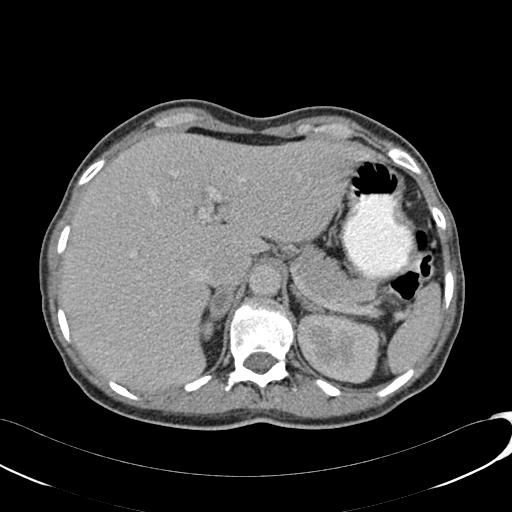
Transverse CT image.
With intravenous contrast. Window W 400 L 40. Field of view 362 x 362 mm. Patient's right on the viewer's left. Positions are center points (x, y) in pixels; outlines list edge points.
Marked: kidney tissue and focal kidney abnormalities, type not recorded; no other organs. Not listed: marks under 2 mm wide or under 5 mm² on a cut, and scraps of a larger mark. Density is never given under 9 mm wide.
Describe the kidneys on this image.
The right renal parenchyma is at center (208, 330). Left kidney tissue: outline (313, 315) (326, 316) (344, 322) (358, 323) (375, 330) (378, 340) (375, 368) (371, 375) (362, 380) (364, 382) (343, 382) (337, 379) (330, 378) (329, 376) (323, 375) (320, 372) (318, 372) (307, 361) (303, 352) (301, 351) (301, 346) (298, 343) (297, 329) (300, 321) (307, 316), at the level of its upper pole.
No focal abnormality is marked in either kidney on this image.